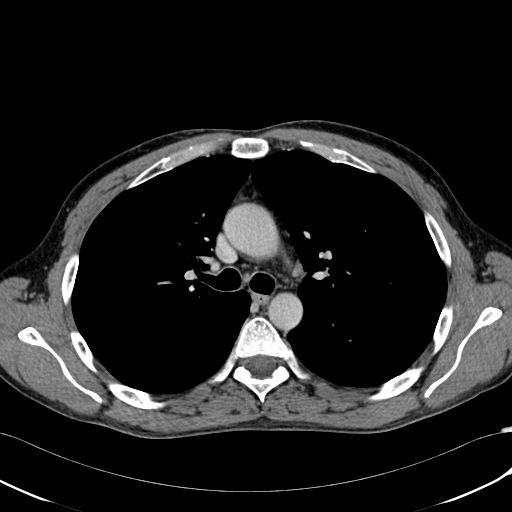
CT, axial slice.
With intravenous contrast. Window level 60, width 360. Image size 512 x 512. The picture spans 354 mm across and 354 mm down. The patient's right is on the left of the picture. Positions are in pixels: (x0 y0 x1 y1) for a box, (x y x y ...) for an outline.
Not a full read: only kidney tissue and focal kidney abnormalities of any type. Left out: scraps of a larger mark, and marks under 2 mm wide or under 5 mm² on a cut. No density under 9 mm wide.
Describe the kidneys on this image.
The slice lies above the level of the kidneys, by roughly 20 cm; no kidney tissue is cut.